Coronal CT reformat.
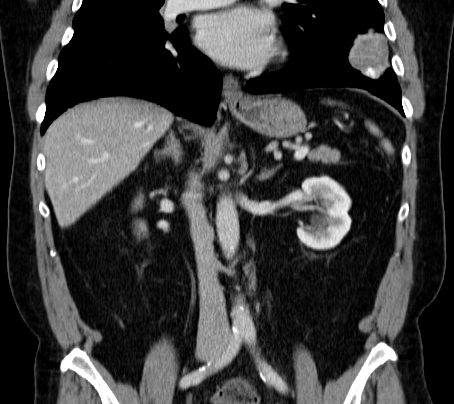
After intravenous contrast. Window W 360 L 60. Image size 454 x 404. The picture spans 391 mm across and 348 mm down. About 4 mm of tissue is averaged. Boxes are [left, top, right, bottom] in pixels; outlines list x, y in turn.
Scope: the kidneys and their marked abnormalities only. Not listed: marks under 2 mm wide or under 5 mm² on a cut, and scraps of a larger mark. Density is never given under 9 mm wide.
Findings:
No right kidney on this image. Left kidney tissue: [295, 174, 353, 252].
Left renal focal lesion, at [311, 213, 323, 223]; only its edge is cut here.